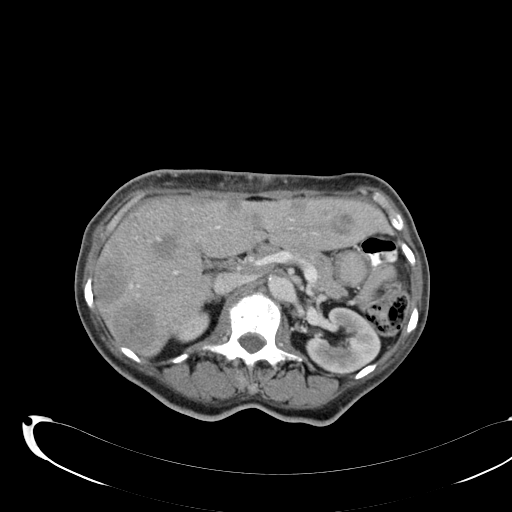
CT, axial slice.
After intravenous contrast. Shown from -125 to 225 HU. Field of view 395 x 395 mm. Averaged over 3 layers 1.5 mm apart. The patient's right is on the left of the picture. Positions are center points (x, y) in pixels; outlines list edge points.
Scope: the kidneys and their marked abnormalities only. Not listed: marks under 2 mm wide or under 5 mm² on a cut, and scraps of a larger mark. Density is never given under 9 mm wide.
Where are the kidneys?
Right kidney tissue: outline (202, 313) (205, 313) (208, 318) (208, 324) (206, 328) (198, 336) (196, 336) (194, 338) (182, 340) (178, 335) (181, 329) (194, 317) (196, 317); the slice crosses its upper pole. Left kidney tissue: outline (338, 307) (353, 310) (359, 313) (377, 333) (380, 340) (380, 351) (376, 357) (360, 369) (351, 373) (338, 373) (331, 370) (327, 370) (311, 358) (308, 353) (308, 342) (312, 340) (325, 340) (337, 349) (341, 349) (354, 339) (355, 335) (351, 331) (340, 324) (333, 324) (330, 322) (329, 312), at the level of its interpolar region.
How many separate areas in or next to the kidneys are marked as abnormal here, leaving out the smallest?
None to list on this cut.
The right kidney shows no marked focal lesion here.